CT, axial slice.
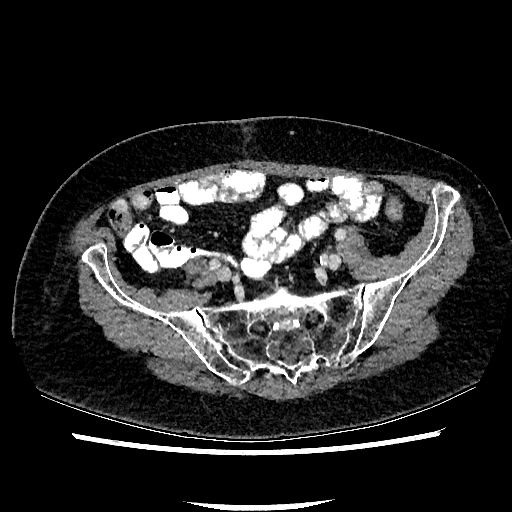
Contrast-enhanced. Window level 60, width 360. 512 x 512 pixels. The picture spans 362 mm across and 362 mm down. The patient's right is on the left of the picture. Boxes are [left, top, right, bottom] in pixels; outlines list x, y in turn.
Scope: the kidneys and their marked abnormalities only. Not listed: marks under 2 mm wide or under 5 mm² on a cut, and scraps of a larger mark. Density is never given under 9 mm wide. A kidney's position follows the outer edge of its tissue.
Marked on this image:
The slice lies below the level of the kidneys, by roughly 7 cm; no kidney tissue is cut.